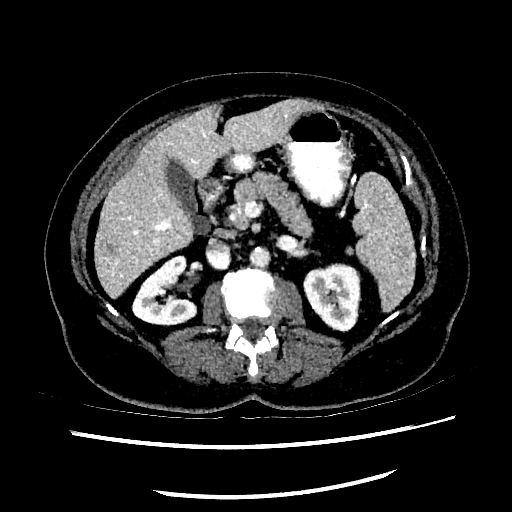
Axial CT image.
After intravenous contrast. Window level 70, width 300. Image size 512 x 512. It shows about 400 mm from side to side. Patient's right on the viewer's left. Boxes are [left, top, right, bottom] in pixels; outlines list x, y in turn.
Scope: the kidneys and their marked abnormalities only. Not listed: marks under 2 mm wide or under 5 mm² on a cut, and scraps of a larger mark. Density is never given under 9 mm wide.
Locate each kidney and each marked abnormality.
Right kidney tissue: [131, 254, 199, 327]; the slice crosses its interpolar region. The left renal parenchyma is at [303, 263, 362, 333], at the level of its upper pole.
No focal abnormality is marked in either kidney on this image.